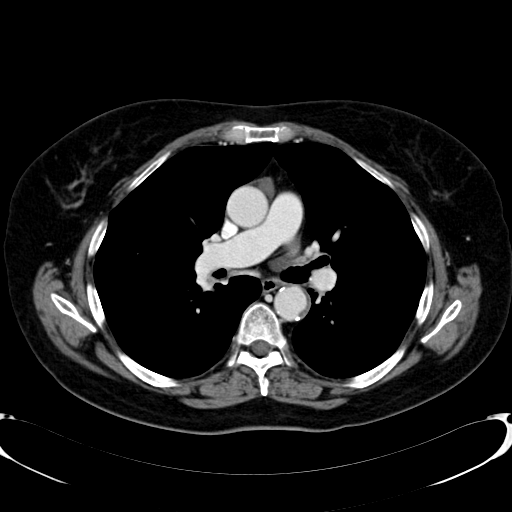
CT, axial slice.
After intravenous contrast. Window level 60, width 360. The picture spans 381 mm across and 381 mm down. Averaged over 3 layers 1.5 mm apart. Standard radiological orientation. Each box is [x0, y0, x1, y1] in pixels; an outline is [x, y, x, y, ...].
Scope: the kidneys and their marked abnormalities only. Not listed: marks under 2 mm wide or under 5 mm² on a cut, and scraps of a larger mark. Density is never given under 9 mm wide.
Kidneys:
No kidney is on this slice, which lies roughly 14 cm above the level of the kidney.